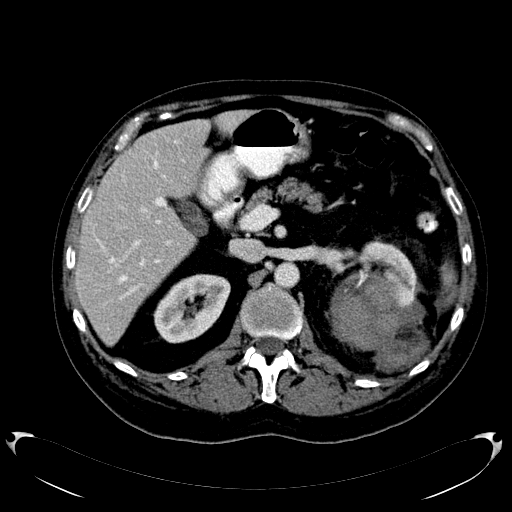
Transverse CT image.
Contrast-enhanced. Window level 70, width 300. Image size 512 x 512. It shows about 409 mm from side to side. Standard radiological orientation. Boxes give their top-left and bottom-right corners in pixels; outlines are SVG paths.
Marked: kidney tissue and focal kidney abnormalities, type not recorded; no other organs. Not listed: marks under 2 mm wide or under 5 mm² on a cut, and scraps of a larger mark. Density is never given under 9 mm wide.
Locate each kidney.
Right kidney x1=152 y1=272 x2=233 y2=345. Left kidney tissue: outline M377 241L397 247L410 261L415 272V275H417V301L411 302L404 306H398V284L387 278L382 273H376L377 265L376 263L371 268L373 275L370 276L363 284H357L359 280L357 274L358 273L356 271L363 269V266L361 263L362 250L369 243Z.
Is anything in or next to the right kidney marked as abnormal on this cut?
No. No focal abnormality is marked in the right kidney on this image.
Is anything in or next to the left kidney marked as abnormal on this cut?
Yes. The left kidney has a focal abnormality of 88 x 63 mm, outline M375 273H383L388 278L398 283L397 304L399 306H403L410 302L417 301L424 310L421 328L424 331L429 342V350L422 359L414 365L410 366V368L404 370L384 372L382 370L377 369L378 367L375 363L376 355L374 350L360 349L350 346L349 343L345 342L335 332L332 326V304L334 295L340 284L352 274L358 275L359 281L357 283L362 284L369 276Z; attenuation near 40 HU, darker than the nearby kidney tissue (about 90 HU).